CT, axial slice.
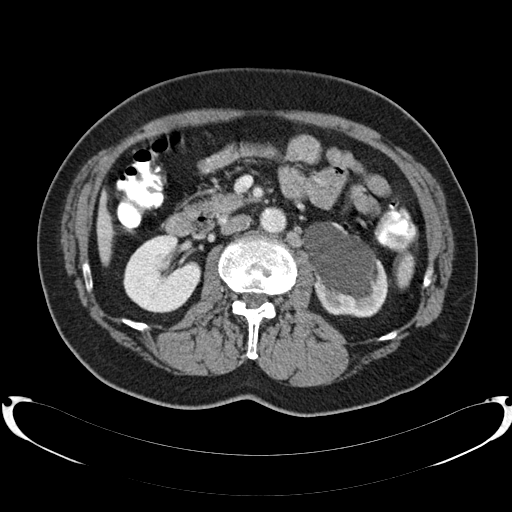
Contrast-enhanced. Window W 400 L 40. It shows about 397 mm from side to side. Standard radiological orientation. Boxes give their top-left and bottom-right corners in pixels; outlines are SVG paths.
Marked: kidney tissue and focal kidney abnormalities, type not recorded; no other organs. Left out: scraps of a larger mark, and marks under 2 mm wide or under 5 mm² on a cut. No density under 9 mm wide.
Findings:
The right renal parenchyma is at x1=122 y1=234 x2=202 y2=314, at the level of its middle third. Left kidney x1=313 y1=259 x2=390 y2=319, cut through its middle third.
No abnormality is recorded in either kidney on this cut.